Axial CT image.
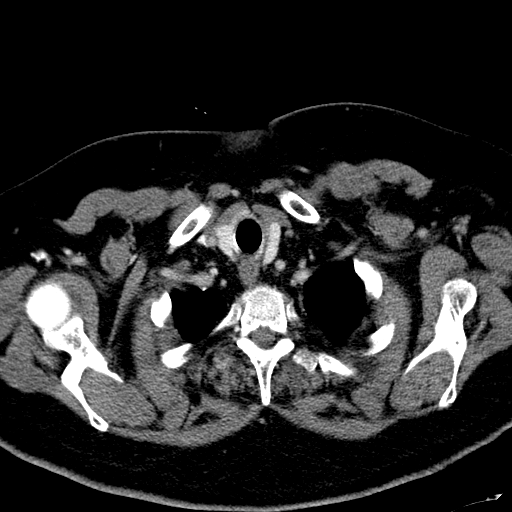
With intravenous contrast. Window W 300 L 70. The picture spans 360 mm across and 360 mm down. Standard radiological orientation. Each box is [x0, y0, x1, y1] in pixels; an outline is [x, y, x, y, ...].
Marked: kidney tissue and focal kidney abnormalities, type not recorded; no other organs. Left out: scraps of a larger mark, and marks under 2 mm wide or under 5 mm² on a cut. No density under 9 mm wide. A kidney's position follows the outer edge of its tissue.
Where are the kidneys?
The slice lies above the level of the kidneys, by roughly 26 cm; no kidney tissue is cut.
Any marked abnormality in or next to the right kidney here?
No.
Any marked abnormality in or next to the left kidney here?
No.